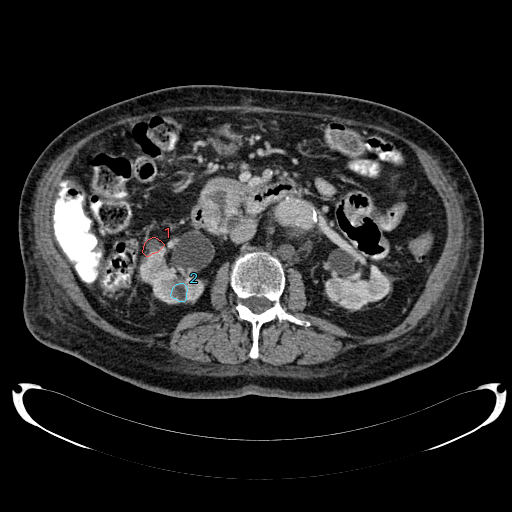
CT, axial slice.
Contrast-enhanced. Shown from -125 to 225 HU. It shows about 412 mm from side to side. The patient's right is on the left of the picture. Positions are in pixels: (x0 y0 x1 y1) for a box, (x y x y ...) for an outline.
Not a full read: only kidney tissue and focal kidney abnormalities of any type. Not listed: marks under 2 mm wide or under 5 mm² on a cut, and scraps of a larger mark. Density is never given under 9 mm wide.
Right kidney tissue: outline (162 246 165 246 167 251 163 258 162 263 164 266 167 267 168 270 171 271 178 278 193 276 203 282 204 290 198 299 193 302 184 302 186 289 183 285 180 285 174 289 172 295 179 300 183 301 178 304 164 302 155 296 154 288 145 282 142 275 140 280 140 266 144 257 152 252 157 251), at the level of its middle third. Left kidney tissue: (322 263 392 313), cut through its middle third.
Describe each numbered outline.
1. The right kidney has a focal abnormality of 16 mm, anterior part, about 20 HU inside, hypodense to the adjacent parenchyma (105 HU).
2. 13 mm focal abnormality of the right kidney, posteromedial part, attenuation near -5 HU, lower than the kidney tissue beside it (about 90 HU).
Marked but not outlined on the picture:
Focal abnormality of the left kidney, at (336 297 343 303); under 5 mm on this cut.